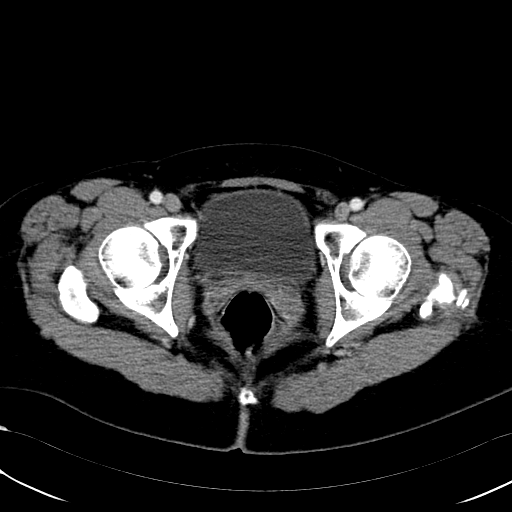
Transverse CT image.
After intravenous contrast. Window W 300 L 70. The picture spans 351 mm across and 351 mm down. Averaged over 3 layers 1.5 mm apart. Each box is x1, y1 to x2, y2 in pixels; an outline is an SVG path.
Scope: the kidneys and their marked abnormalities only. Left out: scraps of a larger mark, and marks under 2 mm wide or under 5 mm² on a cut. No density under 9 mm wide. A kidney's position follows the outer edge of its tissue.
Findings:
This slice is roughly 18 cm below the level of the kidneys and shows no kidney.